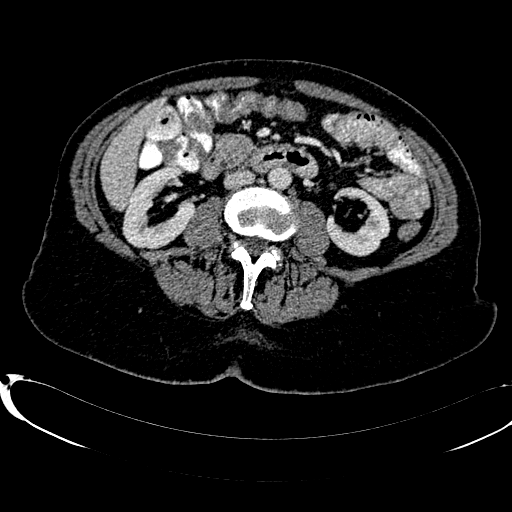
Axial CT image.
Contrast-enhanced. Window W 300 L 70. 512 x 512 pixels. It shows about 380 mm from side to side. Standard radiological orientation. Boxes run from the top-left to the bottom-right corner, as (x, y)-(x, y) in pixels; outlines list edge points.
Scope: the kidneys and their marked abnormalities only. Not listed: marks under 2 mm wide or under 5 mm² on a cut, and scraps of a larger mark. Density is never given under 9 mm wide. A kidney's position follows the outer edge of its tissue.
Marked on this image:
Right kidney tissue: (121, 166)-(197, 251), at the level of its interpolar region. Left kidney tissue: (325, 186)-(391, 258).
No lesion is recorded in either kidney on this cut.